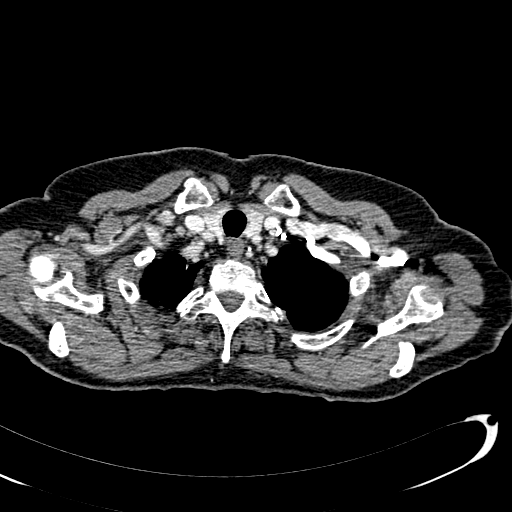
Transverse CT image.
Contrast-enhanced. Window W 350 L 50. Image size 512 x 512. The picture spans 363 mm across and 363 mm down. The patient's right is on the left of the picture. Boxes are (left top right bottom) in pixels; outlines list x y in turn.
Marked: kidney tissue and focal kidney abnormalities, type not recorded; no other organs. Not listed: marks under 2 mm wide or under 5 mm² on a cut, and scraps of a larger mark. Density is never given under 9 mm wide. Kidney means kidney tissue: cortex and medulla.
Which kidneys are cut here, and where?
This slice is about 25 cm above the level of the kidneys and shows no kidney.
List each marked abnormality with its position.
None.